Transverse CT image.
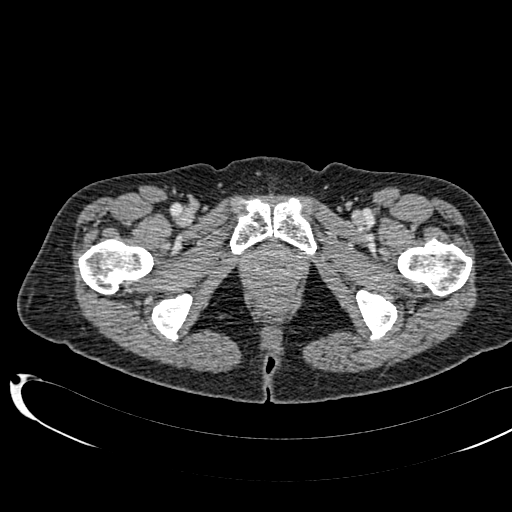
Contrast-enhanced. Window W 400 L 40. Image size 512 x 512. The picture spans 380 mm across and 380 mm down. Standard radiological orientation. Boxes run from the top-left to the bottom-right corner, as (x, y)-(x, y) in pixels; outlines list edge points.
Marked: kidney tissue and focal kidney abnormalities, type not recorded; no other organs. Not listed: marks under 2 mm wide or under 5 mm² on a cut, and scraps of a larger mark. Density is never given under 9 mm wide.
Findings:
No kidney is on this slice, which lies about 20 cm below the level of the kidneys.